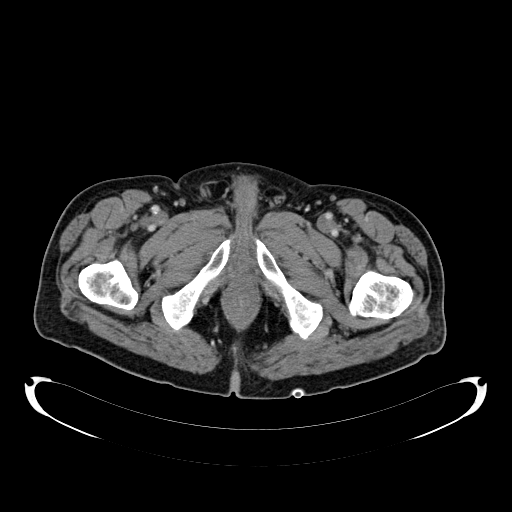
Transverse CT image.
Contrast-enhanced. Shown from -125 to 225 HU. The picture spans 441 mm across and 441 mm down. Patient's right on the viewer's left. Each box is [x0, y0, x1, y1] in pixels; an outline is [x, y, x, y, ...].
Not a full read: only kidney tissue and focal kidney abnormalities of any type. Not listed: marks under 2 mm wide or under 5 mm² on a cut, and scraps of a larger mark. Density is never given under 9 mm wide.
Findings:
The slice lies below the level of the kidneys, by roughly 17 cm; no kidney tissue is cut.